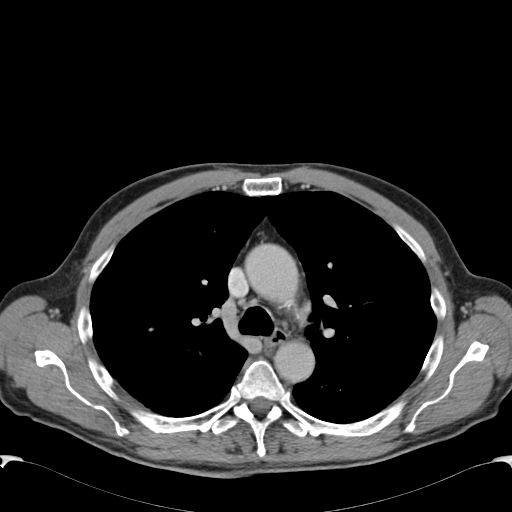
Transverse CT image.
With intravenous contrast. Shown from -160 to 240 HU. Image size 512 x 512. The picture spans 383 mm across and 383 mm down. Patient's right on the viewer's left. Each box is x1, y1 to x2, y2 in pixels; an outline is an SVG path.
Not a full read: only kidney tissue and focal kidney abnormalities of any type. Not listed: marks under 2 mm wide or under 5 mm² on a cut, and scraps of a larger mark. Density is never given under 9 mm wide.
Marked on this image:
This slice is roughly 17 cm above the level of the kidneys and shows no kidney.